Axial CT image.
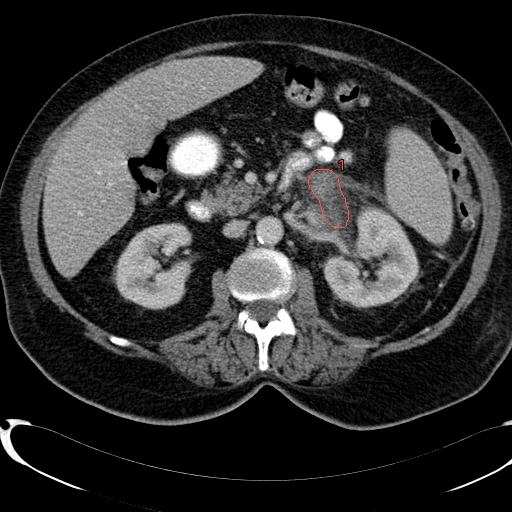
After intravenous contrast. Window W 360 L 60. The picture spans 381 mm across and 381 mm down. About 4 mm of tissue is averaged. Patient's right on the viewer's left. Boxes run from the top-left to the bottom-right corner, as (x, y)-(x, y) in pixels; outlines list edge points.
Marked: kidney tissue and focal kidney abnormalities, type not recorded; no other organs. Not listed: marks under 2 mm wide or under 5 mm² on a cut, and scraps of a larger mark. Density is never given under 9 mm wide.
The right renal parenchyma is at (114, 222)-(193, 311), at the level of its interpolar region. Left kidney tissue: outline (367, 210) (382, 211) (385, 214) (390, 215) (399, 224) (404, 233) (406, 234) (407, 238) (409, 239) (411, 245) (413, 246) (415, 254) (417, 255) (418, 274) (417, 278) (411, 283) (406, 292) (396, 300) (388, 302) (387, 304) (368, 306) (367, 308) (359, 308) (358, 306) (352, 305) (350, 302) (341, 300) (333, 292) (328, 282) (325, 280) (324, 266) (328, 258) (341, 257) (346, 261) (359, 263) (357, 265) (359, 266) (360, 270) (359, 277) (362, 281) (375, 281) (378, 279) (378, 271) (382, 268) (384, 263) (390, 260) (390, 256) (384, 253) (381, 254) (379, 257) (364, 258) (361, 252) (357, 249) (356, 245) (357, 238) (359, 237) (359, 225) (357, 224) (357, 218) (359, 217) (361, 212).
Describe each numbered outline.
1. 46 x 22 mm mass next to the left kidney, more likely arising from the adrenal gland than from the kidney; attenuation near 35 HU.